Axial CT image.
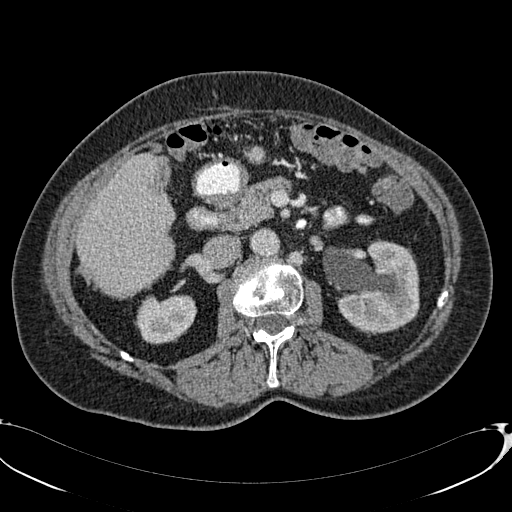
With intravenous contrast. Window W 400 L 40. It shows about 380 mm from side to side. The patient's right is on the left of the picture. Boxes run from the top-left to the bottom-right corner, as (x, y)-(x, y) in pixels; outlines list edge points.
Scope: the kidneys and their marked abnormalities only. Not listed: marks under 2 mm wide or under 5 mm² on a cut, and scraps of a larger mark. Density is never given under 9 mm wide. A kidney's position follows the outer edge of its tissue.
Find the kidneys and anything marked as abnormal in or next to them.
Right kidney tissue: (134, 294)-(198, 346). Left kidney tissue: (337, 239)-(422, 335); the slice crosses its mid portion.
No focal abnormality is marked in either kidney on this image.